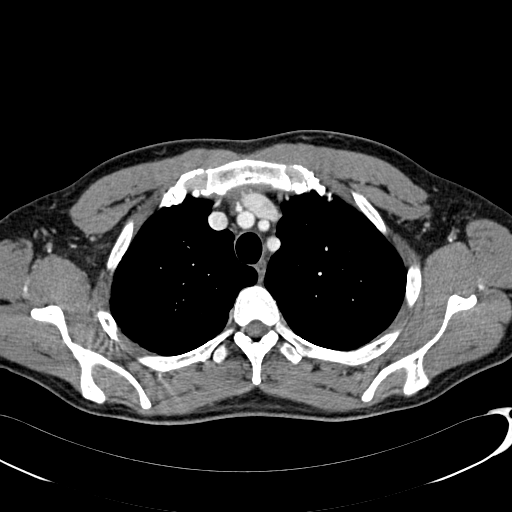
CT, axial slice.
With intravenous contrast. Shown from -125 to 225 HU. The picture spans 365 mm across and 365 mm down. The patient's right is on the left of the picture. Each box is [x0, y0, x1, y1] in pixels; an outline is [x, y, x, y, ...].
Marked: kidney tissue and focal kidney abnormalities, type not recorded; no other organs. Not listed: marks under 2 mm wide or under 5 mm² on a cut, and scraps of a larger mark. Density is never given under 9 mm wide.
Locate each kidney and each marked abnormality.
This slice is about 23 cm above the level of the kidneys and shows no kidney.